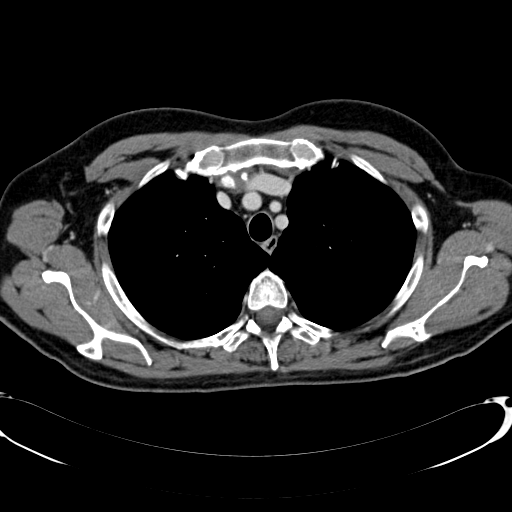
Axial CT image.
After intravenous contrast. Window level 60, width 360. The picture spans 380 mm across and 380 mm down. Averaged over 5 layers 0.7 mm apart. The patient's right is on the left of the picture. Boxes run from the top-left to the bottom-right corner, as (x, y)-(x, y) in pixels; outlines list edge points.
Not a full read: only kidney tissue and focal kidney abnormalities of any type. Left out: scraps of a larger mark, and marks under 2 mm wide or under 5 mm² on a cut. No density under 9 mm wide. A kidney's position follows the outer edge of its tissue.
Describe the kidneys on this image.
This slice is about 20 cm above the level of the kidneys and shows no kidney.